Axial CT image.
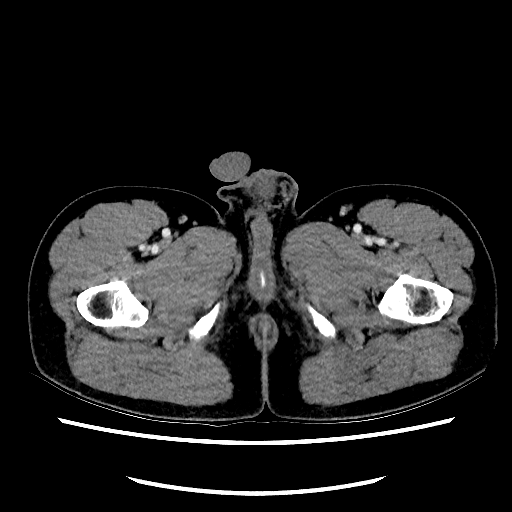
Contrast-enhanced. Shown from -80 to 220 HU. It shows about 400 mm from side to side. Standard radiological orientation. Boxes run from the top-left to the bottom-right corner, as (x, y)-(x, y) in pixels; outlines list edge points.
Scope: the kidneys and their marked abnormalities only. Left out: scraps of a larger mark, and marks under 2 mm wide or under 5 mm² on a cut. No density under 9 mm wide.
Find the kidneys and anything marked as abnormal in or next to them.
This slice is roughly 25 cm below the level of the kidneys and shows no kidney.